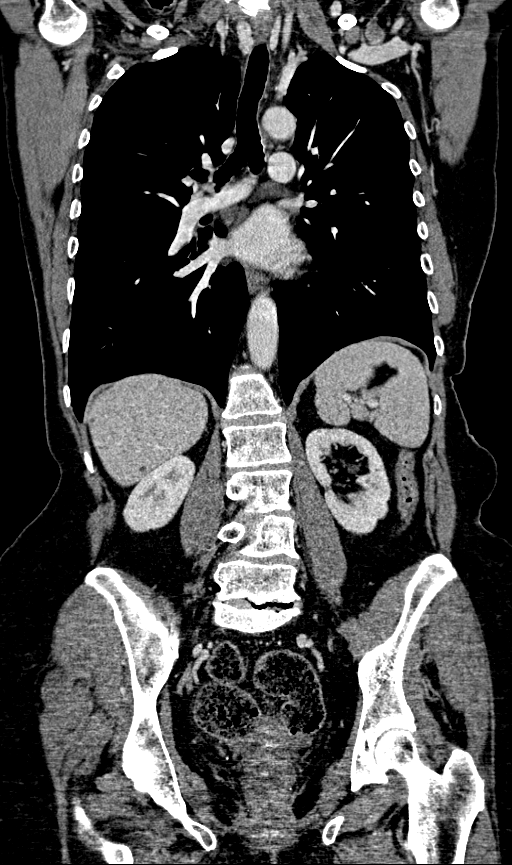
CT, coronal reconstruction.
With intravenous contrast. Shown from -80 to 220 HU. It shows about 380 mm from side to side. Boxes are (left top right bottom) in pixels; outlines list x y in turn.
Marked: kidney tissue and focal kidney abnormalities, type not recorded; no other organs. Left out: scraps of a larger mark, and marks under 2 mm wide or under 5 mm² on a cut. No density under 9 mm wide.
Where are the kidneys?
Right kidney (122 454 197 533). The left renal parenchyma is at (304 426 393 537).
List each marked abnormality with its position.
No focal abnormality is marked in either kidney on this image.